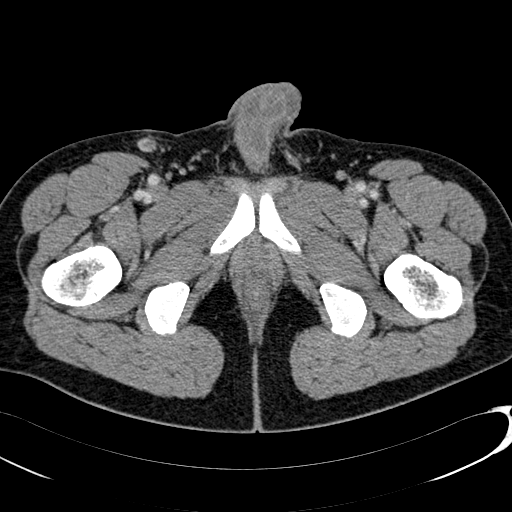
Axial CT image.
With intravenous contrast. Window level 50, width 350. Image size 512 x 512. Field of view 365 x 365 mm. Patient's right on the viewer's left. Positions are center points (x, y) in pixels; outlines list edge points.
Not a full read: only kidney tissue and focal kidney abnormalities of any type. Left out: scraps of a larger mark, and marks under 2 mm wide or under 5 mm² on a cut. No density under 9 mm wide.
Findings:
The slice lies below the level of the kidneys, by roughly 24 cm; no kidney tissue is cut.